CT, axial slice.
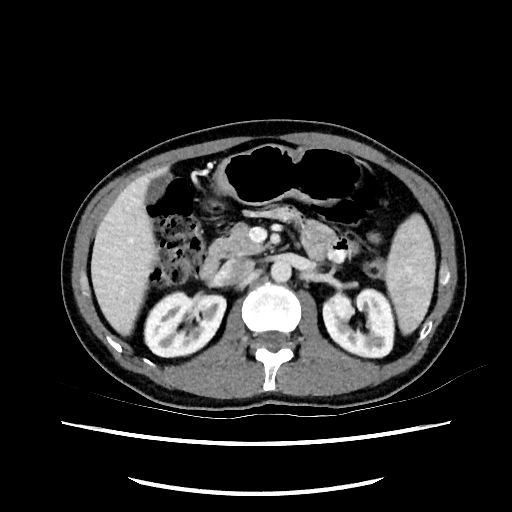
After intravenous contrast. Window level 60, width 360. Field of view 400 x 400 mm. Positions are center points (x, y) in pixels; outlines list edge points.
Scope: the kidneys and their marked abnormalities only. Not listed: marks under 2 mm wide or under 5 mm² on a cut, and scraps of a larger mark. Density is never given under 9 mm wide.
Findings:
Right kidney tissue: outline (182, 293) (188, 296) (190, 299) (191, 298) (195, 305) (198, 300) (203, 297) (221, 295) (226, 300) (226, 310) (224, 316) (221, 318) (221, 321) (214, 334) (204, 344) (189, 353) (188, 356) (159, 356) (150, 348) (146, 339) (148, 320) (153, 310) (162, 301) (172, 295). Left kidney tissue: outline (364, 289) (374, 289) (385, 296) (392, 310) (394, 320) (393, 349) (384, 358) (365, 358) (357, 356) (343, 349) (332, 338) (324, 323) (323, 309) (325, 303) (334, 295) (343, 295) (348, 297) (351, 303) (350, 320) (347, 324) (350, 328) (355, 333) (359, 329) (364, 335) (369, 334) (371, 332) (365, 326) (366, 317) (364, 313) (362, 311) (359, 311) (356, 306) (357, 295) (360, 293) (360, 291).
No focal abnormality is marked in either kidney on this image.